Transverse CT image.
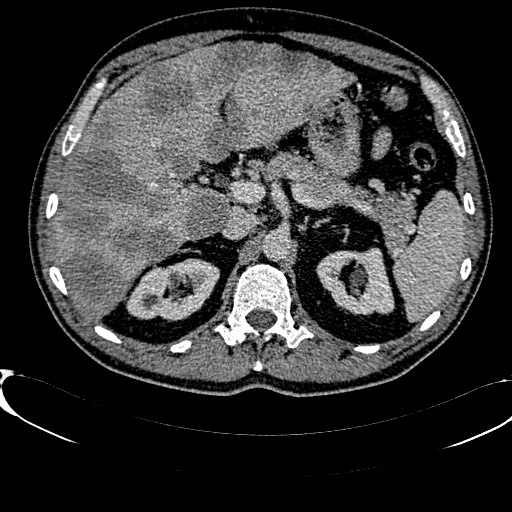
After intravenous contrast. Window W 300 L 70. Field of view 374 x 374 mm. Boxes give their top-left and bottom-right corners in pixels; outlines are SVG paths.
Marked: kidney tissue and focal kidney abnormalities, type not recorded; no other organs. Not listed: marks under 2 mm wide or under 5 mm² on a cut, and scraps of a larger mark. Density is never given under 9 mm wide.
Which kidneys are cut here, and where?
Right kidney tissue: x1=127 y1=257 x2=222 y2=322. The left renal parenchyma is at x1=315 y1=247 x2=395 y2=317.
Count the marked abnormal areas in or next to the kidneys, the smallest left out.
Two.
Focal abnormality of the right kidney, lateral part, 12 mm, at x1=141 y1=293 x2=160 y2=310; average density 10 HU, near water density, lower than the kidney tissue beside it (about 125 HU).
Focal abnormality of the right kidney, 13 mm, at x1=168 y1=271 x2=184 y2=290; about 15 HU inside, near water density, hypodense to the adjacent parenchyma (120 HU).
No focal abnormality is recorded in the left kidney on this cut.